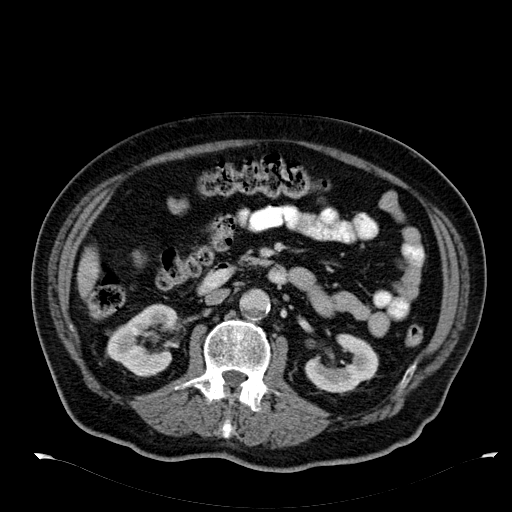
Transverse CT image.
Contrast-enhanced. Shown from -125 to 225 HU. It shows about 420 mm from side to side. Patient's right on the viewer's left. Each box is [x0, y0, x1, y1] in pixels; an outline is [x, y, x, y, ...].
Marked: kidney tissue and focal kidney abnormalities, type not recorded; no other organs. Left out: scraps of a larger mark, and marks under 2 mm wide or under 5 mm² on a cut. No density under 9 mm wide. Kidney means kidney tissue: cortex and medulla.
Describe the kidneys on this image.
Right kidney tissue: outline [154, 305, 163, 305, 172, 308, 177, 315, 176, 327, 172, 329, 163, 329, 162, 325, 159, 323, 152, 325, 145, 331, 144, 334, 138, 336, 137, 343, 145, 347, 145, 349, 150, 354, 157, 354, 158, 352, 168, 351, 172, 356, 172, 361, 168, 365, 168, 367, 164, 369, 162, 372, 150, 375, 149, 377, 139, 377, 137, 374, 129, 371, 121, 362, 113, 360, 108, 355, 108, 341, 117, 329, 131, 321, 134, 317, 139, 315, 146, 308]. Left kidney tissue: outline [341, 334, 349, 334, 355, 336, 356, 338, 366, 341, 377, 354, 378, 368, 374, 377, 368, 380, 364, 380, 355, 389, 346, 391, 345, 393, 333, 393, 332, 391, 319, 389, 315, 384, 313, 384, 307, 377, 305, 367, 306, 363, 312, 360, 313, 358, 318, 358, 319, 361, 325, 367, 328, 368, 343, 368, 346, 364, 351, 363, 352, 357, 354, 356, 349, 351, 344, 350, 343, 347, 336, 340].
The right kidney shows no marked lesion here.